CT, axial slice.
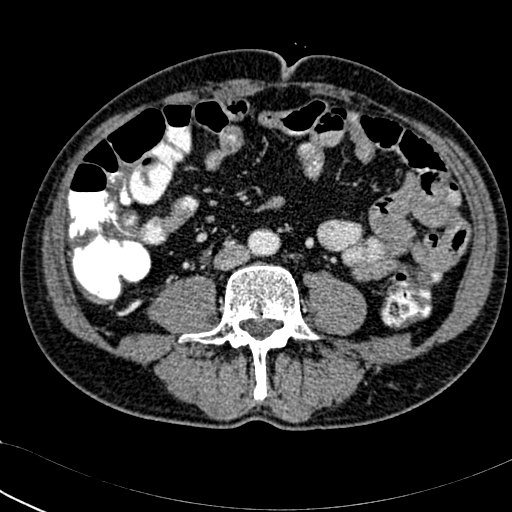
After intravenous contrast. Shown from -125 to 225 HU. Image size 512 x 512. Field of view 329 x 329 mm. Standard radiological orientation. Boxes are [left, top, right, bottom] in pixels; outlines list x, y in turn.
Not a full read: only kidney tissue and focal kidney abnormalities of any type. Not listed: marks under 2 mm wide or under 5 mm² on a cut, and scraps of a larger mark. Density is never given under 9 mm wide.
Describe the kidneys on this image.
No kidney is on this slice, which lies less than 3 cm below the level of the kidney.